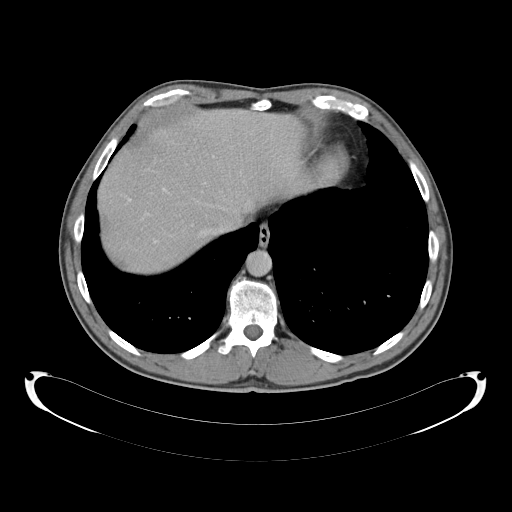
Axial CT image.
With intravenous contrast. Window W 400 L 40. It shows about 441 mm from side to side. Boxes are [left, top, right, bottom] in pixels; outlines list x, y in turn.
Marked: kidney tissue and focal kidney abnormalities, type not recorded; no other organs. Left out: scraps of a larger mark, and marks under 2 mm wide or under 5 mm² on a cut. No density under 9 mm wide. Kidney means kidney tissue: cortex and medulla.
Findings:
The slice lies above the level of the kidneys, by roughly 5 cm; no kidney tissue is cut.